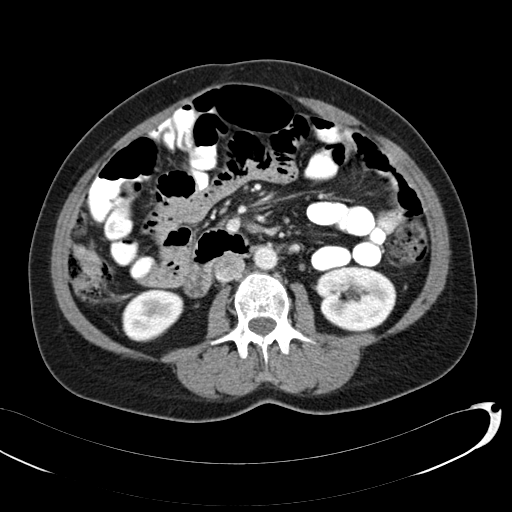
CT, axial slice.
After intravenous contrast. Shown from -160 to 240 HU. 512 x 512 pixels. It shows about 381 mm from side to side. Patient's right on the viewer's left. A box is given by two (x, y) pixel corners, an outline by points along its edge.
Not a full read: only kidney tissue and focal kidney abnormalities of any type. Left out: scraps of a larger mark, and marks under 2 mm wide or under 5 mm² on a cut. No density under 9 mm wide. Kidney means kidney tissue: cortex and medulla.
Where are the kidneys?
Right kidney tissue: outline (148, 290) (161, 290) (165, 292) (171, 292) (172, 294) (176, 294) (183, 301) (183, 310) (181, 311) (180, 316) (177, 318) (175, 323) (171, 327) (166, 329) (163, 333) (161, 333) (159, 336) (154, 337) (151, 340) (134, 340) (126, 335) (124, 325) (125, 310) (134, 298) (140, 296), at the level of its lower third. Left kidney tissue: outline (346, 267) (368, 268) (378, 271) (379, 273) (383, 274) (394, 286) (394, 306) (392, 307) (391, 312) (386, 318) (386, 320) (378, 327) (368, 329) (367, 331) (349, 331) (348, 329) (341, 328) (338, 325) (333, 324) (321, 312) (321, 302) (323, 298) (317, 292) (318, 280) (320, 279) (320, 277) (326, 275) (324, 274) (325, 272).
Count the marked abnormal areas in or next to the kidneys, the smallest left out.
None.
No lesion is recorded in either kidney on this cut.